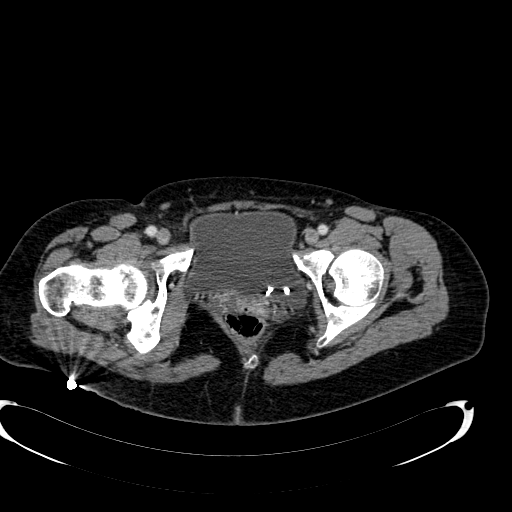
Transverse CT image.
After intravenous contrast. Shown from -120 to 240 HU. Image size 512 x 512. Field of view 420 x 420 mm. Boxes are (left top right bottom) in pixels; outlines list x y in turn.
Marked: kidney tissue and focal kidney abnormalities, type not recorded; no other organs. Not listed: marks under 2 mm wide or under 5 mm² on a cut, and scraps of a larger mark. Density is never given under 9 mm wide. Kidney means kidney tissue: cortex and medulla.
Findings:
The slice lies below the level of the kidneys, by roughly 19 cm; no kidney tissue is cut.